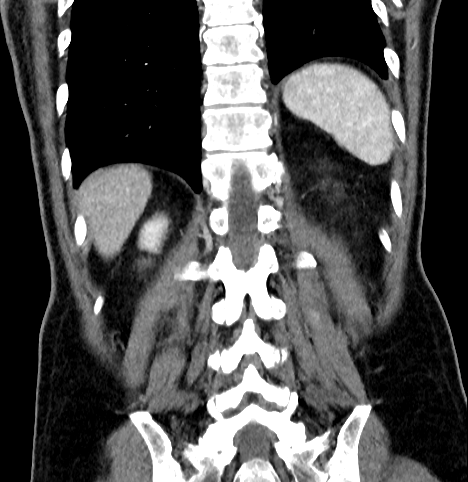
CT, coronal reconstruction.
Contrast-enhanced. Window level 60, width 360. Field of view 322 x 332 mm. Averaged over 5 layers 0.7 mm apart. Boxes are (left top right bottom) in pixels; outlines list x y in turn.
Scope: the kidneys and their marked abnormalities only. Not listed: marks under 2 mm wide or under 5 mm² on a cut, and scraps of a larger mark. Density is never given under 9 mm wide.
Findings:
Right kidney tissue: (138 215 168 252). No left kidney on this image.
The right kidney shows no marked abnormality here.